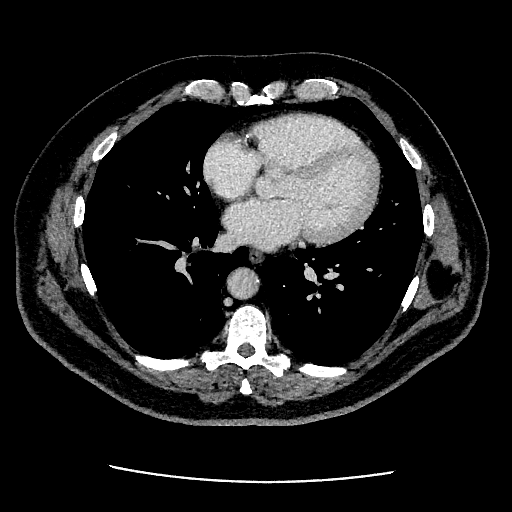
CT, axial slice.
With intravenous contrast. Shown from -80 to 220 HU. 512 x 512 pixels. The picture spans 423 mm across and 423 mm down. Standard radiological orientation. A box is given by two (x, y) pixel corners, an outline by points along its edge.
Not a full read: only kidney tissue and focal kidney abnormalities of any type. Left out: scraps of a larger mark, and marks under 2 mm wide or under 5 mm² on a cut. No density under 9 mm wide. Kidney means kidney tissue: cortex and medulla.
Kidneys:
No kidney is on this slice, which lies roughly 11 cm above the level of the kidneys.